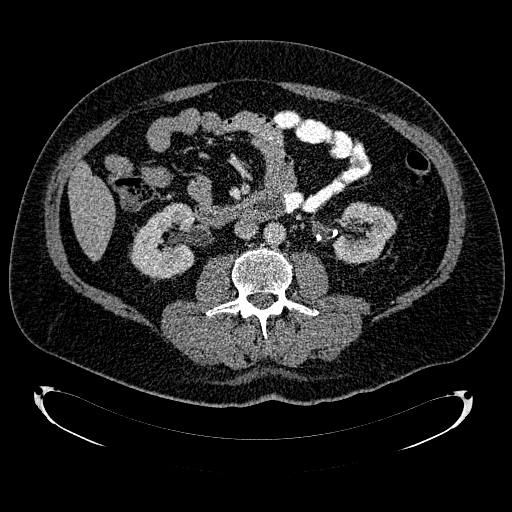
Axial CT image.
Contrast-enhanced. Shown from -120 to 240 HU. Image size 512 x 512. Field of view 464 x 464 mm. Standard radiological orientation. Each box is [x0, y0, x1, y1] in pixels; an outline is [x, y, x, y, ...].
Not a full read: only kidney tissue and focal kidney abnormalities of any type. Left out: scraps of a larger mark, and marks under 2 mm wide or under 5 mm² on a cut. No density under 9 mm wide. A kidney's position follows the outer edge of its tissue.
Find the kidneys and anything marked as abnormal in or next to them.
Right kidney tissue: [129, 201, 197, 281]. The left renal parenchyma is at [332, 201, 399, 267].
No focal abnormality is marked in either kidney on this image.